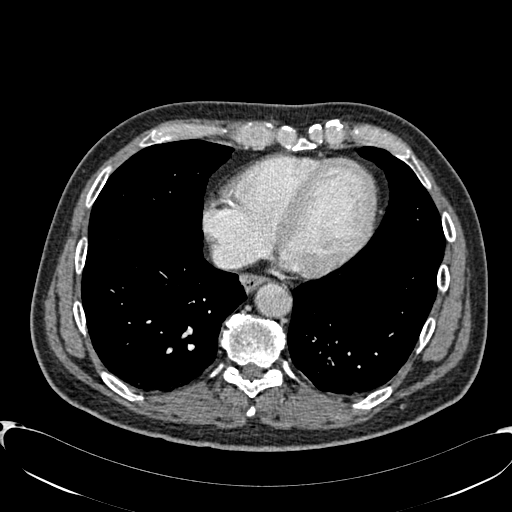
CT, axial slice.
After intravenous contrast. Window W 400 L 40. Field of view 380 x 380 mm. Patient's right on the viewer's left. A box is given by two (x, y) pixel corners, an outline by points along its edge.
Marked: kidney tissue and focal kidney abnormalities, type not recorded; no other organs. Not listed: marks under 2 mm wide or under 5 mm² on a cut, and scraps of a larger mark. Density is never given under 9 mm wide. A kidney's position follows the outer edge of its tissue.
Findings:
This slice is roughly 7 cm above the level of the kidney and shows no kidney.